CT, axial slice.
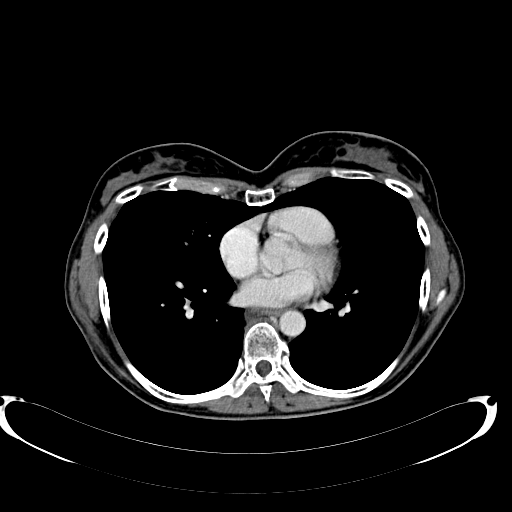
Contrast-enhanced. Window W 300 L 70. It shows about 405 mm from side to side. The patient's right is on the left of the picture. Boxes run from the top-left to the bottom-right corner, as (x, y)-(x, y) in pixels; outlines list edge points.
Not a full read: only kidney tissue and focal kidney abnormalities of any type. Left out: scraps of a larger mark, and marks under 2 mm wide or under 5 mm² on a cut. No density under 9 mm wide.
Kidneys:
No kidney is on this slice, which lies roughly 11 cm above the level of the kidney.